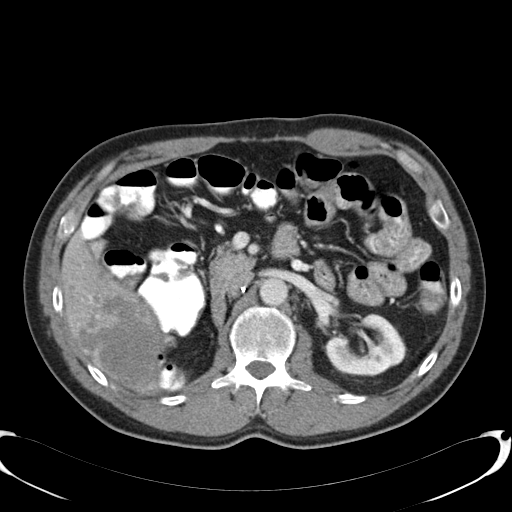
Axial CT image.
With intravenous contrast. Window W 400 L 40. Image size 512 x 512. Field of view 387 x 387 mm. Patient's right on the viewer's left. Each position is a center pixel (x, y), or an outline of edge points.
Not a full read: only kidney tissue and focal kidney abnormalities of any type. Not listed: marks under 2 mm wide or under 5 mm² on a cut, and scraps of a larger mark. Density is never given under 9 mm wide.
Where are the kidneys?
The right kidney is absent. Left kidney tissue: outline (368, 315) (381, 316) (382, 318) (388, 320) (396, 328) (398, 334) (401, 337) (402, 342) (405, 345) (404, 359) (401, 363) (391, 366) (385, 372) (375, 374) (374, 376) (369, 376) (368, 374) (351, 374) (341, 372) (329, 360) (327, 355) (328, 341) (333, 337) (343, 337) (344, 339) (347, 339) (349, 348) (358, 356) (367, 355) (370, 351) (370, 348) (373, 345) (379, 344) (381, 340) (381, 337) (378, 335) (378, 333) (374, 331) (372, 328) (366, 327) (364, 324) (364, 319), cut through its mid portion.
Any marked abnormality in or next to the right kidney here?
No.
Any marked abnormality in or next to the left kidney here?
No. No lesion is recorded in the left kidney on this cut.